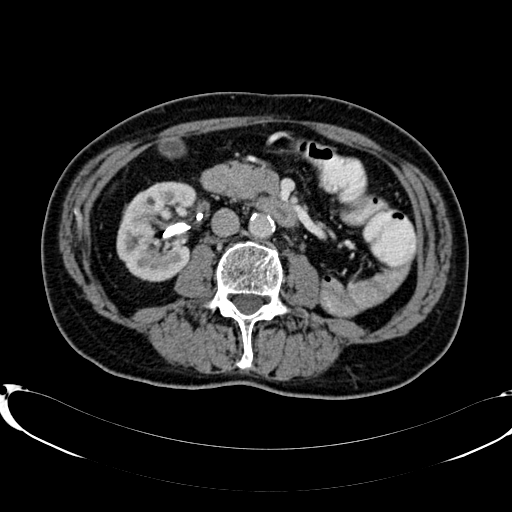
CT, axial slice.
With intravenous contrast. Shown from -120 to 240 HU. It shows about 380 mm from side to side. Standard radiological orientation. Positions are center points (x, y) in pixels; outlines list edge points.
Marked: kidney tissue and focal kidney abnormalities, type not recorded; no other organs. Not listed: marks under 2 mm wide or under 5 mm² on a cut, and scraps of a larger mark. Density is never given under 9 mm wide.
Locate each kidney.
Right kidney tissue: outline (164, 182) (178, 182) (190, 186) (196, 194) (196, 200) (191, 206) (183, 206) (179, 203) (176, 203) (175, 205) (168, 206) (163, 212) (156, 215) (155, 220) (151, 223) (151, 248) (159, 248) (159, 251) (162, 252) (164, 249) (170, 249) (172, 245) (179, 243) (189, 249) (189, 260) (187, 261) (185, 267) (171, 278) (161, 280) (160, 282) (148, 282) (147, 280) (141, 279) (138, 276) (133, 275) (129, 271) (125, 262) (120, 259) (120, 256) (116, 248) (116, 241) (121, 221) (123, 220) (125, 209) (133, 200) (133, 198) (136, 195) (142, 193) (143, 191) (149, 189) (150, 187) (157, 185) (158, 183), cut through its interpolar region. The left renal fossa holds no kidney.
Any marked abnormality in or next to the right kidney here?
Yes. Right renal lesion, at center (135, 239); seen only at its margin on this cut. 7 x 6 mm lesion of the right kidney, anterior part, at center (150, 201).
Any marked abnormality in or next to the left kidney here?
No.